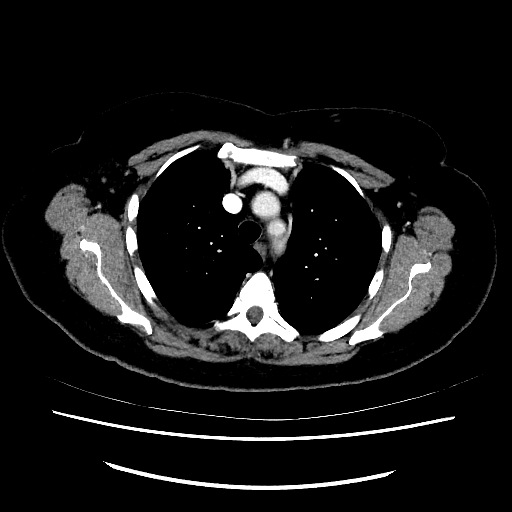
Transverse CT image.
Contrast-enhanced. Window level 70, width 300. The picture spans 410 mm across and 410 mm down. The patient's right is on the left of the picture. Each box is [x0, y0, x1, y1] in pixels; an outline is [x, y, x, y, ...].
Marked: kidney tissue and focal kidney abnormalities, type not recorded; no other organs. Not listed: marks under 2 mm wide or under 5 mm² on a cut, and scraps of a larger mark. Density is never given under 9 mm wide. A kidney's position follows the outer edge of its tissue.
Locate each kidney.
No kidney is on this slice, which lies roughly 19 cm above the level of the kidneys.
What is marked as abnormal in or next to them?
None.